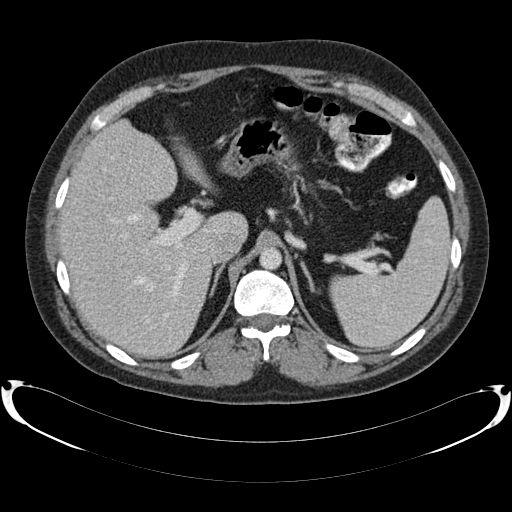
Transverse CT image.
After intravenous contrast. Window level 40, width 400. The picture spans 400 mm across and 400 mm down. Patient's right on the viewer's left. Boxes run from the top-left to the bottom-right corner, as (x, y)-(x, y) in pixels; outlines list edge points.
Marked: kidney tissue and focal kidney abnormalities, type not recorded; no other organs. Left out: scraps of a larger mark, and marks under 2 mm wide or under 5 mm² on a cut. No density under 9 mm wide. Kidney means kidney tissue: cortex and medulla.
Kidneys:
The slice lies above the level of the kidneys, by less than 3 cm; no kidney tissue is cut.